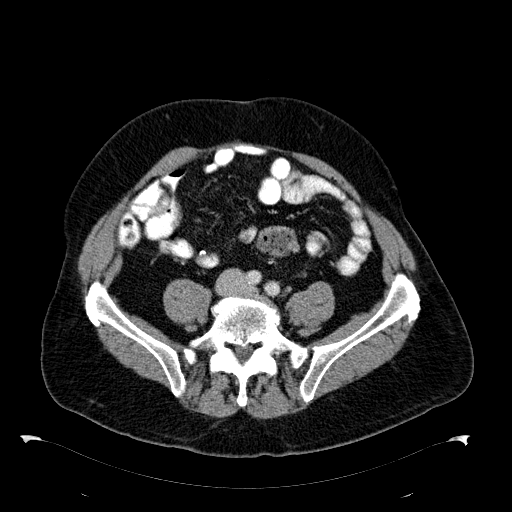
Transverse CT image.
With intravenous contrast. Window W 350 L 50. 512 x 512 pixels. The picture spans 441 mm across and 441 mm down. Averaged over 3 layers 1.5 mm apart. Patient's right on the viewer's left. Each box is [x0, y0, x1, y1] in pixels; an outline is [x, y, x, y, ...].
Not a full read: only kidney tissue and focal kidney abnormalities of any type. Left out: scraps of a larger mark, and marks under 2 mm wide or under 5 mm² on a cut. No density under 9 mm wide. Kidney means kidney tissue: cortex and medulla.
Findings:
No kidney is on this slice, which lies about 7 cm below the level of the kidneys.